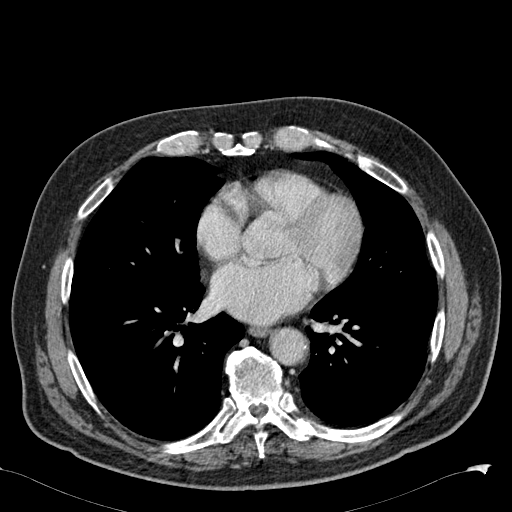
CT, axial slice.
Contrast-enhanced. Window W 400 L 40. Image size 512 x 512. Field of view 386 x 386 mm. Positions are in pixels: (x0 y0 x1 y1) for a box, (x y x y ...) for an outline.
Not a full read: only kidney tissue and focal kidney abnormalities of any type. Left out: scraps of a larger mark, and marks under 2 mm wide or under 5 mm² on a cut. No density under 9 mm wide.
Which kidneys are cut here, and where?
No kidney is on this slice, which lies roughly 14 cm above the level of the kidney.
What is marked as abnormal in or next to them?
None.